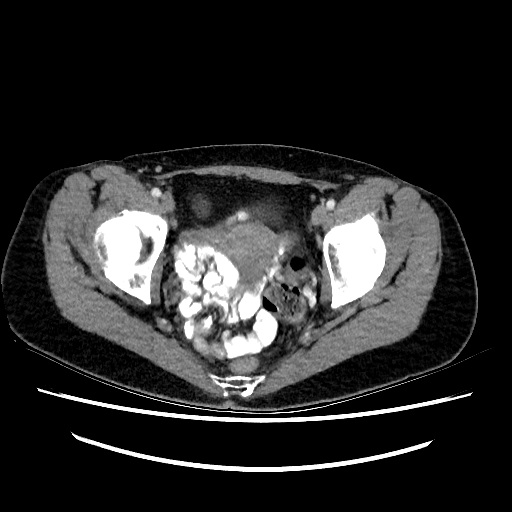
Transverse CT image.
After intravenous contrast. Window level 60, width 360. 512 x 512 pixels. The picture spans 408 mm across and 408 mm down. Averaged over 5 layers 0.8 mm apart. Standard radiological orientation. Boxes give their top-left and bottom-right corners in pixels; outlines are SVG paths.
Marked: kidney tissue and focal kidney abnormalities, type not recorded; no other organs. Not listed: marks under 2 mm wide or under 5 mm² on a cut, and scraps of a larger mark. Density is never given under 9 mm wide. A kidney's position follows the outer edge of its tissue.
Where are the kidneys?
No kidney is on this slice, which lies roughly 17 cm below the level of the kidneys.
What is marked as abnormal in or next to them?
None.